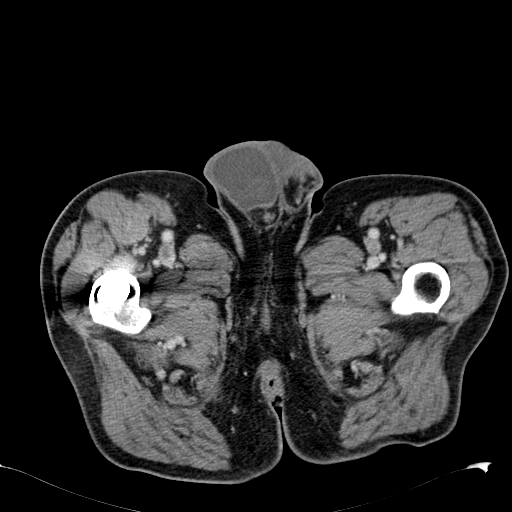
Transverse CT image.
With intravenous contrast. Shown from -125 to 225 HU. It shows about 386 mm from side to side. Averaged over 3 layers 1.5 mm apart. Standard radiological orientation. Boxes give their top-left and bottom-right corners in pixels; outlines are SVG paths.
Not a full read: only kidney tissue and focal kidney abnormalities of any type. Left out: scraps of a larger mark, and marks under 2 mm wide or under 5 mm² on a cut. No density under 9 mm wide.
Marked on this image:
The slice lies below the level of the kidney, by about 22 cm; no kidney tissue is cut.